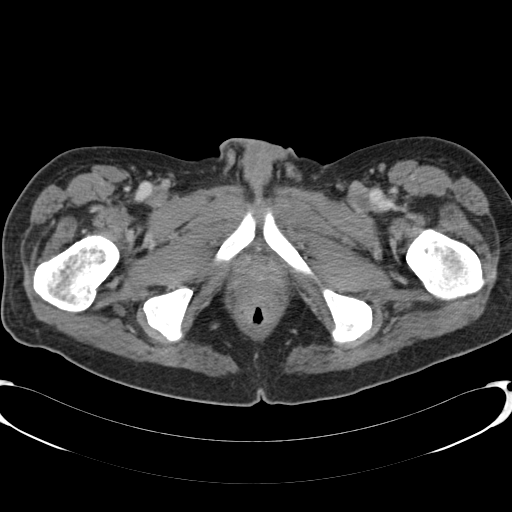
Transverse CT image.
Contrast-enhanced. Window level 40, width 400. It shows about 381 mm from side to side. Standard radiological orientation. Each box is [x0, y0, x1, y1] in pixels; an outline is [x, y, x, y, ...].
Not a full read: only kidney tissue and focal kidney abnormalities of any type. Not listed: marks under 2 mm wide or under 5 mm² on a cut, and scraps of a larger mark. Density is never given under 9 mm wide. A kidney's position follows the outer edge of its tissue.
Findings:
This slice is about 24 cm below the level of the kidneys and shows no kidney.